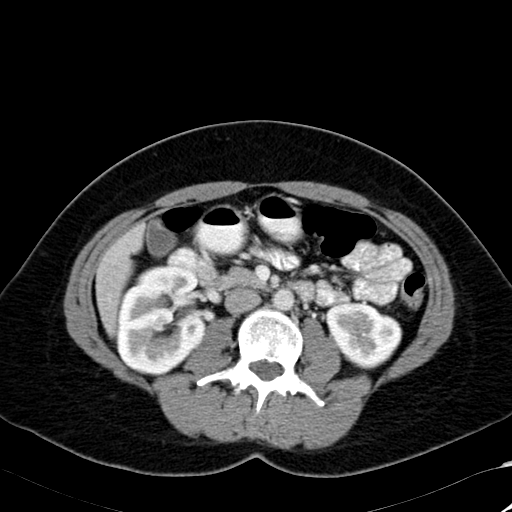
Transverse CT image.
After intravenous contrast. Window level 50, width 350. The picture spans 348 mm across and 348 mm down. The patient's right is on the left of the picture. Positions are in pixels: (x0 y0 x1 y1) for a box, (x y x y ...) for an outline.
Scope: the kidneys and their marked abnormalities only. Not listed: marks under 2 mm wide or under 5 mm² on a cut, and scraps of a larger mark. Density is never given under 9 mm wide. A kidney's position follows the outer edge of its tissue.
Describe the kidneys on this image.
Right kidney (116 264 207 377); the slice crosses its middle third. Left kidney (325 302 403 369); the slice crosses its lower third.
No focal abnormality is marked in either kidney on this image.